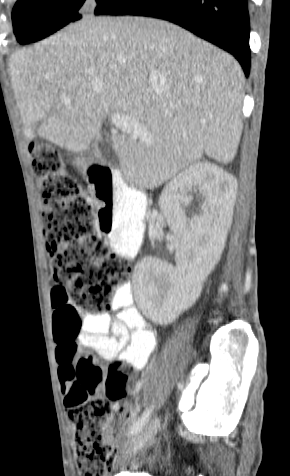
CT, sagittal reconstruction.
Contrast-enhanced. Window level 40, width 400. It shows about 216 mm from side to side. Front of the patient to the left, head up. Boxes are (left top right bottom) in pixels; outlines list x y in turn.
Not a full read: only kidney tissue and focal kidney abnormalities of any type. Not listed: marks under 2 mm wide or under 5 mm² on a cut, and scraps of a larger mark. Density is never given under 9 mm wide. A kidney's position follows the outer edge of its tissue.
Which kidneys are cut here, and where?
Right kidney tissue: (130 159 239 327).
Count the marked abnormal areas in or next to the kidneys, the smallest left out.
None.
No focal abnormality is recorded in the right kidney on this cut.